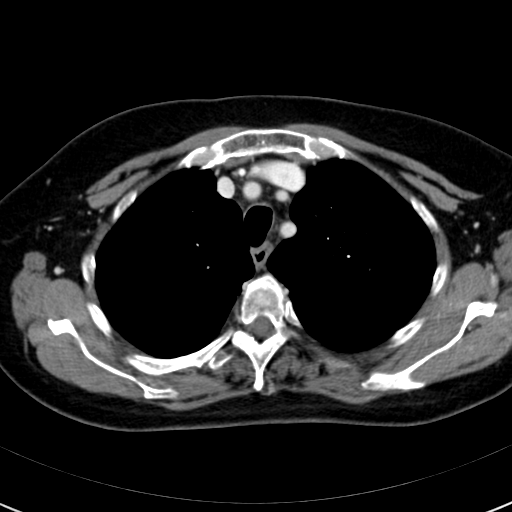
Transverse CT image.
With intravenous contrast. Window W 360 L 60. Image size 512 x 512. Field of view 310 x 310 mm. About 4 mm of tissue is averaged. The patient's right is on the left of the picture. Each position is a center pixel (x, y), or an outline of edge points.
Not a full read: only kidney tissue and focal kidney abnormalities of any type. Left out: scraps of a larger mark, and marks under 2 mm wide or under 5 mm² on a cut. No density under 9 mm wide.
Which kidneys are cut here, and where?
The slice lies above the level of the kidneys, by about 20 cm; no kidney tissue is cut.
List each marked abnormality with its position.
None.